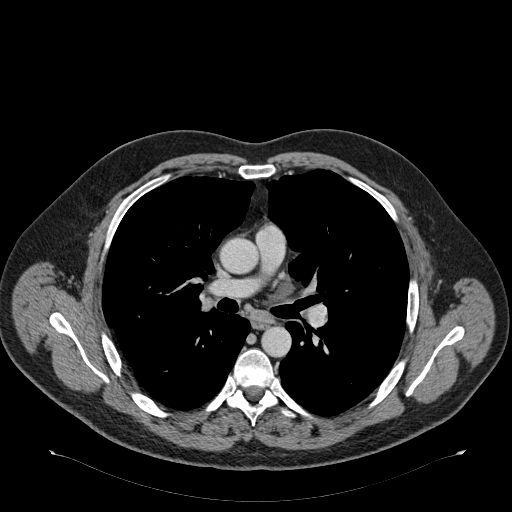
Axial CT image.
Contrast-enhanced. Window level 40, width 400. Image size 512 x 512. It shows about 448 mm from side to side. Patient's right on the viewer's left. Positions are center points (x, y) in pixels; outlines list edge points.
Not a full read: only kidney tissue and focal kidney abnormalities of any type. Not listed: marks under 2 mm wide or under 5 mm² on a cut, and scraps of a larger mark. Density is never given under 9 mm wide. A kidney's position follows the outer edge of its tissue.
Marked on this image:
The slice lies above the level of the kidneys, by roughly 16 cm; no kidney tissue is cut.